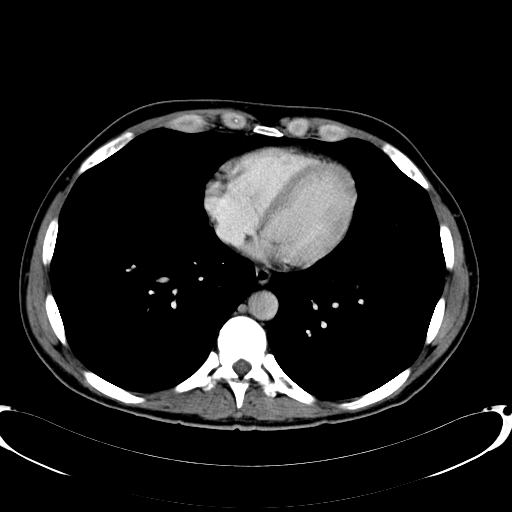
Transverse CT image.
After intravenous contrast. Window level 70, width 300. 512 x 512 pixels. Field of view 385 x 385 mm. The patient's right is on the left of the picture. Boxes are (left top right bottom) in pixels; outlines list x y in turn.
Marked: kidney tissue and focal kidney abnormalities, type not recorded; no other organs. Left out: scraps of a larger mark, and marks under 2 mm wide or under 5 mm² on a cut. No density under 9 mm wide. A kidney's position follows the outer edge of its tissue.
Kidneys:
No kidney is on this slice, which lies about 10 cm above the level of the kidneys.